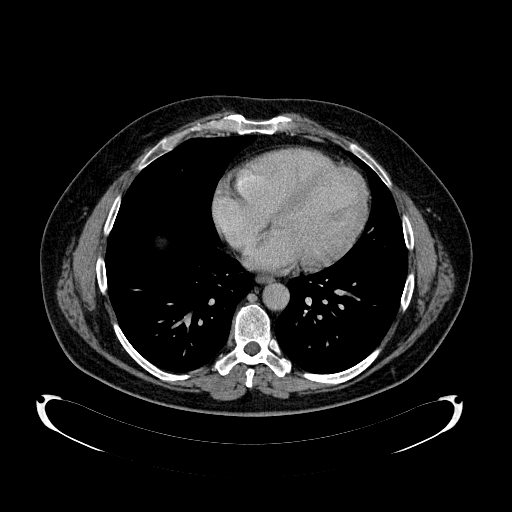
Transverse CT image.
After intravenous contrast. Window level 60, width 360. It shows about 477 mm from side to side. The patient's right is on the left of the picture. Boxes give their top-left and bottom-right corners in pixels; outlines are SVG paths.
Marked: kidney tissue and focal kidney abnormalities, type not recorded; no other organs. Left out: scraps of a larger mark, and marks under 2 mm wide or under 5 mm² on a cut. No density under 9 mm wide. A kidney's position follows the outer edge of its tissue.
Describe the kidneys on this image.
No kidney is on this slice, which lies about 10 cm above the level of the kidneys.